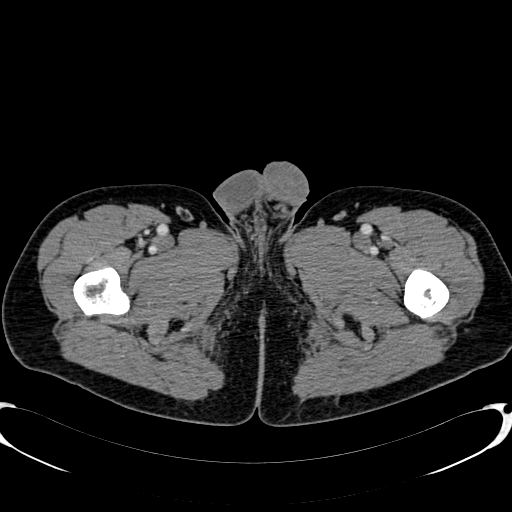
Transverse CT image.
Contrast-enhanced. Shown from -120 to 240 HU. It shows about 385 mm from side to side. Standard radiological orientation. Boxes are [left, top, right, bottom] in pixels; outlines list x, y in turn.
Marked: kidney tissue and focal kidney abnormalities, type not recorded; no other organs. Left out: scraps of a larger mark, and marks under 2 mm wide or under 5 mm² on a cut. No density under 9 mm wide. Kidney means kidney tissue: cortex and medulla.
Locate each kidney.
No kidney is on this slice, which lies roughly 24 cm below the level of the kidneys.
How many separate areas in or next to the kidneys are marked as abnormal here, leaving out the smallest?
None.